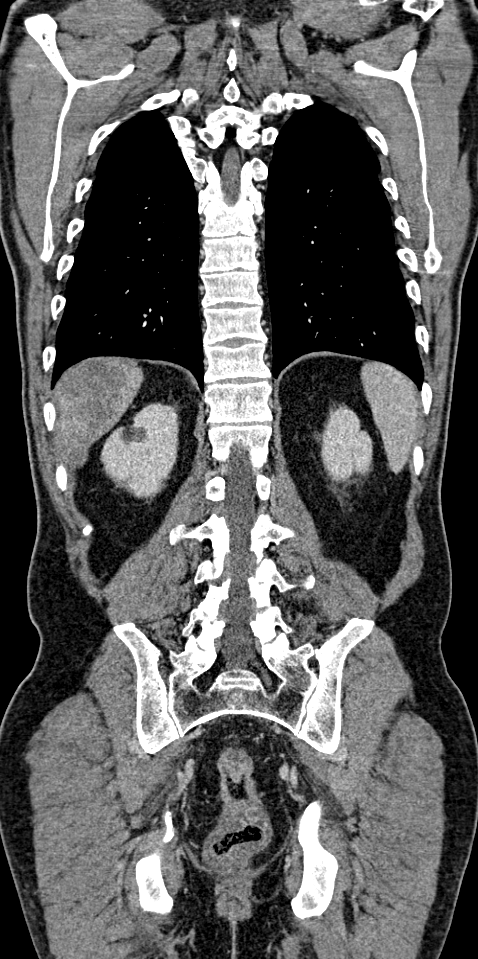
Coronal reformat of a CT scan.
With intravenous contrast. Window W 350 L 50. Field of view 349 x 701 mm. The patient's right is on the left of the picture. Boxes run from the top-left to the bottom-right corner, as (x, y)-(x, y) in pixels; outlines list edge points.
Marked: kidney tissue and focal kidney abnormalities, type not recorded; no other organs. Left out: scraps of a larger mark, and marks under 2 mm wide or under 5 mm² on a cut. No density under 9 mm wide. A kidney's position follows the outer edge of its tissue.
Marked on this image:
Right kidney tissue: outline (154, 403) (159, 403) (163, 406) (175, 410) (178, 425) (177, 451) (175, 453) (175, 460) (171, 470) (166, 479) (164, 479) (161, 482) (160, 489) (156, 493) (150, 495) (140, 495) (136, 493) (133, 488) (127, 483) (119, 483) (105, 469) (102, 453) (109, 437) (119, 428) (123, 428) (122, 440) (126, 444) (128, 444) (131, 441) (139, 442) (143, 440) (146, 437) (146, 433) (141, 427) (133, 427) (134, 418) (141, 410). The left renal parenchyma is at (320, 406)-(374, 482).
[{"finding": "lesion", "kidney": "right", "site": "lateral part", "size": "18 x 14 mm", "density": "mean about 10 HU, hypodense to the adjacent parenchyma (130 HU)", "location": "outline (126, 426) (132, 426) (137, 428) (142, 427) (146, 432) (146, 438) (140, 442) (132, 441) (128, 445) (125, 444) (122, 441) (122, 434) (123, 433) (123, 428)"}]
The left kidney shows no marked lesion here.